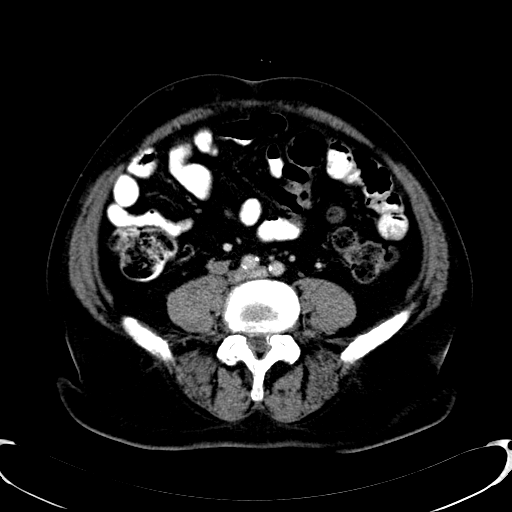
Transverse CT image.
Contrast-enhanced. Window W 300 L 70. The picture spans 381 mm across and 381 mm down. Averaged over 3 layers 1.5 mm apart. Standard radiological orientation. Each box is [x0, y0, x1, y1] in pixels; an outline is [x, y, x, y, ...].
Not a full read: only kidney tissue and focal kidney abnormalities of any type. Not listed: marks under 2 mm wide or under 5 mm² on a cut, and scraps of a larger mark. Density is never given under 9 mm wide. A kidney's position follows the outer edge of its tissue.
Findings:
This slice is about 3 cm below the level of the kidneys and shows no kidney.